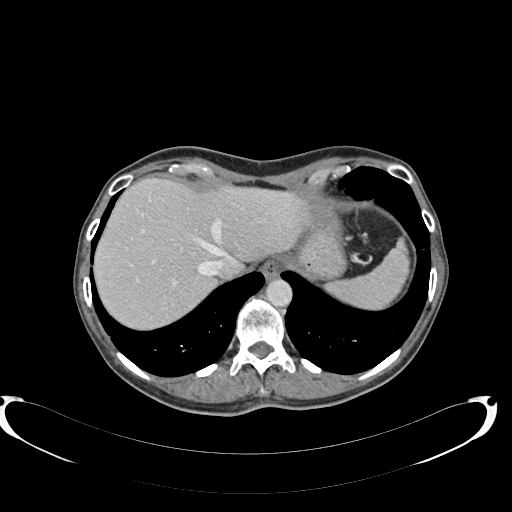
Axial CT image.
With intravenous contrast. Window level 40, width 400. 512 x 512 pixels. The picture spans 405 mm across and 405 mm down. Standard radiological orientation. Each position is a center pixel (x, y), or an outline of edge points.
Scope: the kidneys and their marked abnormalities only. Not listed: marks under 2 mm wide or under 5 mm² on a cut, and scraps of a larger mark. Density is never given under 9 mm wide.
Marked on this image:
This slice is roughly 3 cm above the level of the kidney and shows no kidney.